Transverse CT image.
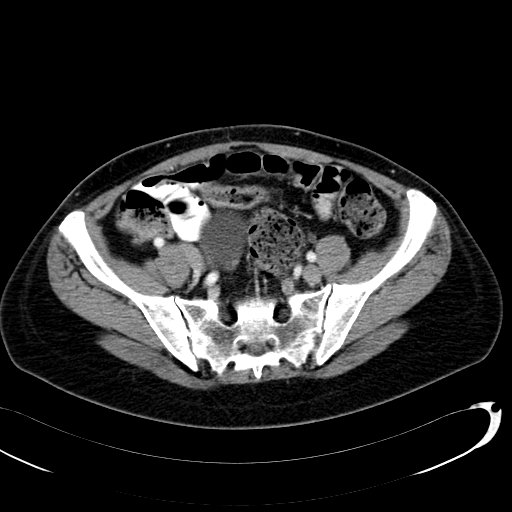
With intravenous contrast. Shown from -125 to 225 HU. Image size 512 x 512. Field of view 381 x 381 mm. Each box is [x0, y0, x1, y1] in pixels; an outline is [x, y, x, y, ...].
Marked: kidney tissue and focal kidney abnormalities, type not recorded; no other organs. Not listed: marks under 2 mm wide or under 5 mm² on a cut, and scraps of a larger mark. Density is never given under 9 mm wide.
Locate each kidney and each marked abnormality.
This slice is roughly 7 cm below the level of the kidneys and shows no kidney.